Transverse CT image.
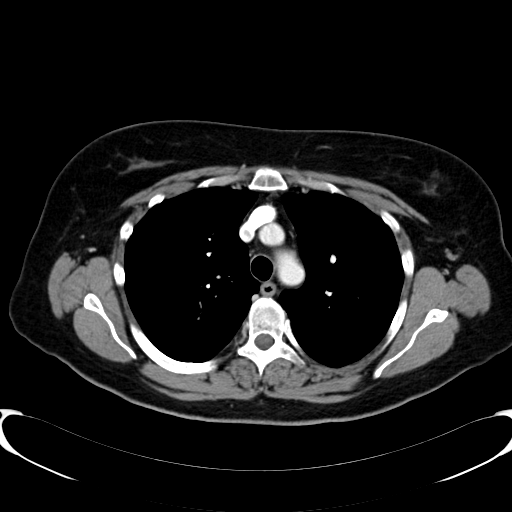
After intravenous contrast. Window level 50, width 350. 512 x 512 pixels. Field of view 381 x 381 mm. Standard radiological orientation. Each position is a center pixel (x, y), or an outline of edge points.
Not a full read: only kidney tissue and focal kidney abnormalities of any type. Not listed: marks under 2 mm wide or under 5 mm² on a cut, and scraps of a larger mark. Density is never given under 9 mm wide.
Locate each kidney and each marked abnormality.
No kidney is on this slice, which lies about 21 cm above the level of the kidneys.